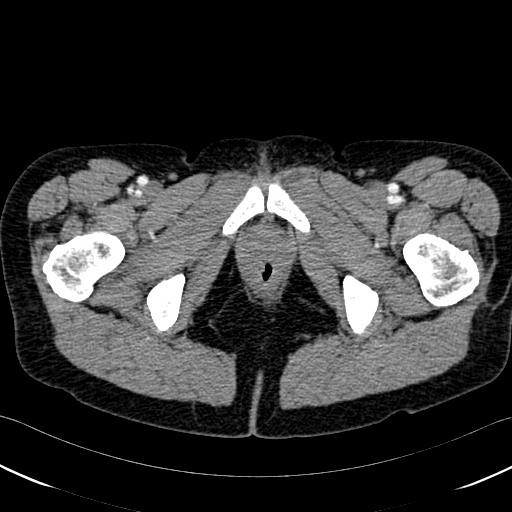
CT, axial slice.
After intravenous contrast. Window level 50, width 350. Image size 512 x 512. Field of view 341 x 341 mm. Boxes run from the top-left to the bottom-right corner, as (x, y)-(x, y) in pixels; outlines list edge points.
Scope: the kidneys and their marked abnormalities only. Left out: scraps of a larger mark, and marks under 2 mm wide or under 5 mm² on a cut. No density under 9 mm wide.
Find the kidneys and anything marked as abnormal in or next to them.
No kidney is on this slice, which lies about 22 cm below the level of the kidneys.